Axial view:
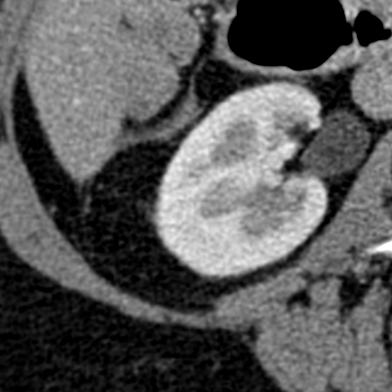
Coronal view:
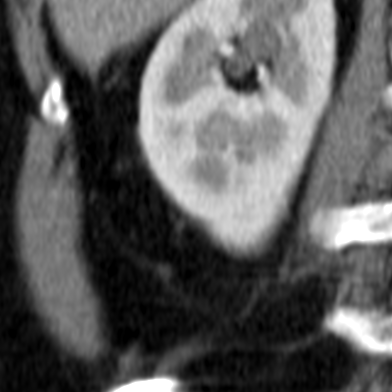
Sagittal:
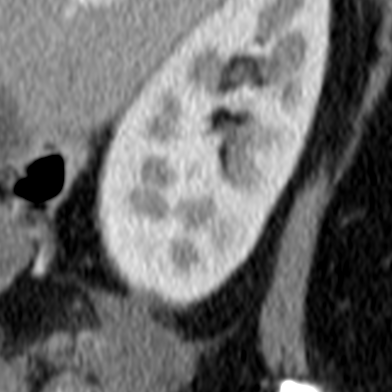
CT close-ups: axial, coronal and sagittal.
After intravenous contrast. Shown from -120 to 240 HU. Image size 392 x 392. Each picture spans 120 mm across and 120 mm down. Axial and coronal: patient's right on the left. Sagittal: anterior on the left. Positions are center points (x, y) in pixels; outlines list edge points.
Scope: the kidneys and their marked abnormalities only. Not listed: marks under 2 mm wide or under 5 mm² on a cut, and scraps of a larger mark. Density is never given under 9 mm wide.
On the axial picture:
Right kidney tissue: outline (267, 83) (302, 85) (305, 90) (308, 90) (313, 95) (313, 98) (320, 105) (318, 121) (293, 124) (286, 131) (286, 136) (279, 143) (277, 152) (284, 162) (281, 172) (282, 179) (289, 180) (297, 175) (317, 175) (323, 181) (323, 186) (328, 189) (328, 205) (323, 209) (323, 216) (318, 221) (318, 225) (313, 228) (313, 231) (308, 236) (305, 236) (303, 241) (297, 244) (291, 253) (286, 253) (281, 260) (258, 266) (251, 273) (209, 275) (192, 270) (185, 261) (179, 260) (179, 257) (169, 250) (167, 243) (162, 240) (160, 234) (157, 223) (157, 200) (162, 186) (162, 178) (167, 175) (167, 168) (172, 163) (172, 159) (176, 157) (182, 141) (185, 141) (191, 135) (191, 132) (202, 126) (208, 116) (218, 108) (218, 105) (231, 99) (233, 95) (239, 92) (252, 90) (255, 85) (265, 85).
No focal abnormality is marked in the right kidney on this image.
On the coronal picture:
Right kidney tissue: outline (197, 0) (333, 0) (334, 3) (336, 32) (329, 99) (313, 132) (307, 154) (297, 173) (280, 218) (272, 232) (252, 250) (236, 250) (229, 247) (202, 222) (190, 217) (180, 209) (169, 197) (167, 191) (151, 169) (139, 138) (140, 88) (152, 54) (157, 49) (160, 39) (169, 29) (170, 25) (partly outside the picture).
No focal lesion is recorded in the right kidney on this cut.
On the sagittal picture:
Right kidney tissue: outline (227, 0) (330, 0) (329, 57) (318, 93) (314, 99) (312, 124) (302, 143) (299, 160) (290, 172) (284, 189) (275, 200) (272, 212) (264, 220) (258, 240) (242, 265) (235, 269) (211, 293) (186, 305) (177, 305) (167, 302) (153, 293) (131, 286) (115, 267) (106, 248) (102, 232) (100, 214) (102, 177) (115, 132) (130, 104) (177, 49) (178, 45) (195, 29) (197, 24).
No focal lesion is recorded in the right kidney on this cut.